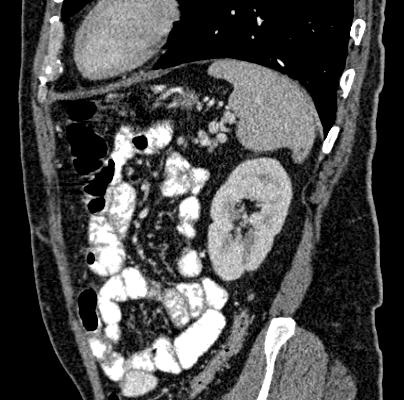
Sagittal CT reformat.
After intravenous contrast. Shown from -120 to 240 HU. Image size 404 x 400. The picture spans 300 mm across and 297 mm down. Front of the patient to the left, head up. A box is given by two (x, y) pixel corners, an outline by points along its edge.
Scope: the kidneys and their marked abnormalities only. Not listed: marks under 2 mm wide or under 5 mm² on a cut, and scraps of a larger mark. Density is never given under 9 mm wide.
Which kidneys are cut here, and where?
The left renal parenchyma is at (205, 156)-(295, 284).
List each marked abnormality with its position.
No abnormality is recorded in the left kidney on this cut.